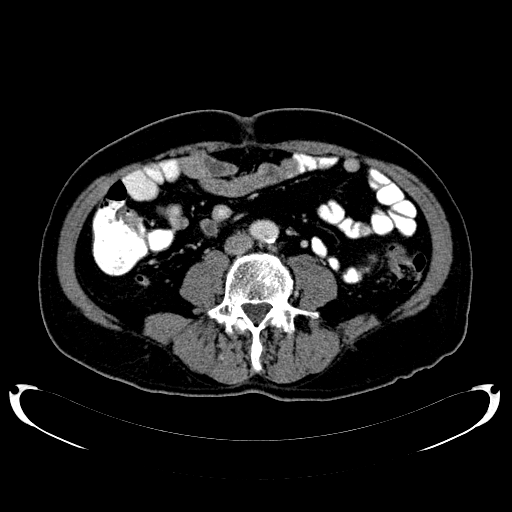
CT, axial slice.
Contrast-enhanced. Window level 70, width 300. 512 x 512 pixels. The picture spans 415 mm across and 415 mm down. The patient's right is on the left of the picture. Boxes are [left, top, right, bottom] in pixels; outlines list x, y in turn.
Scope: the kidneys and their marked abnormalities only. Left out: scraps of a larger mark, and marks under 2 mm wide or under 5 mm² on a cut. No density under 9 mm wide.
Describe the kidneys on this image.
No kidney is on this slice, which lies less than 3 cm below the level of the kidneys.